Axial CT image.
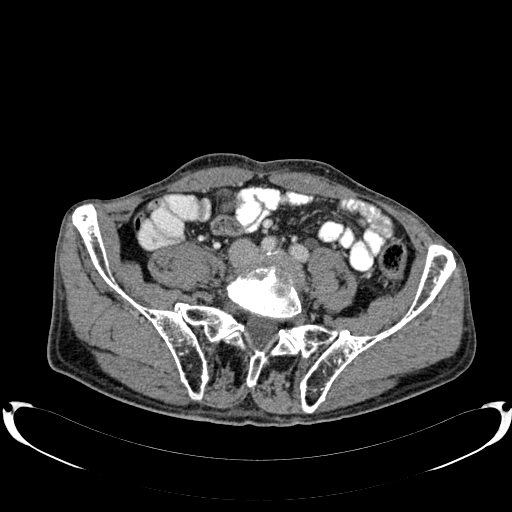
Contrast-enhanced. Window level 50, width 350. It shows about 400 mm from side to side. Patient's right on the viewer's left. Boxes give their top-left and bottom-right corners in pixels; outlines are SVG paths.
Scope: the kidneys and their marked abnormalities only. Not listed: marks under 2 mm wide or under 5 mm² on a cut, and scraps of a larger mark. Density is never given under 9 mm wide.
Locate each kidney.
No kidney is on this slice, which lies roughly 4 cm below the level of the kidneys.
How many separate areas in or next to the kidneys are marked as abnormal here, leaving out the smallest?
None.